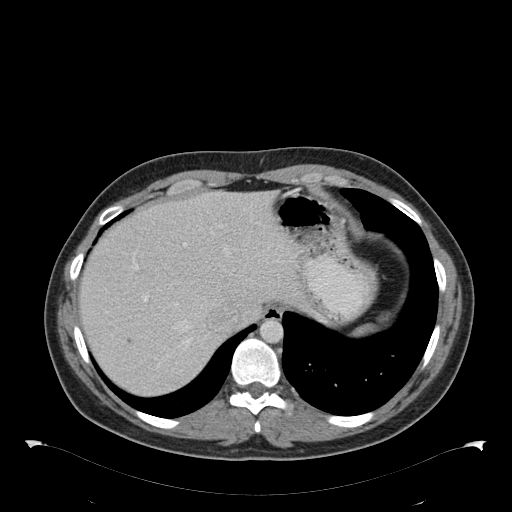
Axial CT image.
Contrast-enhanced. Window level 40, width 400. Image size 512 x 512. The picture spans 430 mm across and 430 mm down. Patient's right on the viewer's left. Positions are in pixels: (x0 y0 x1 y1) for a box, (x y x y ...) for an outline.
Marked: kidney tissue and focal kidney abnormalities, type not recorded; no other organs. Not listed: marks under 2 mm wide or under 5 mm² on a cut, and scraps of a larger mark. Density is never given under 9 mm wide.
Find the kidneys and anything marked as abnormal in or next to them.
This slice is about 4 cm above the level of the kidneys and shows no kidney.